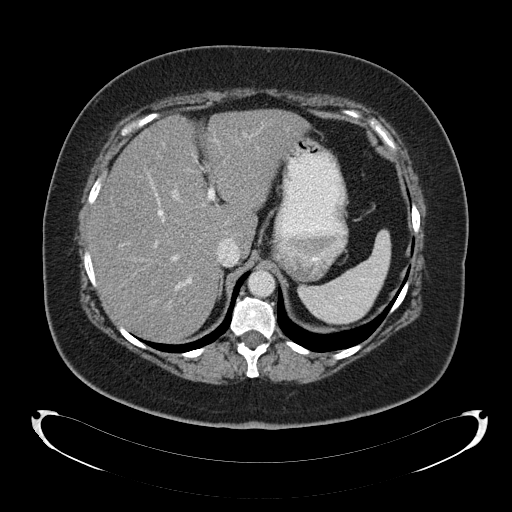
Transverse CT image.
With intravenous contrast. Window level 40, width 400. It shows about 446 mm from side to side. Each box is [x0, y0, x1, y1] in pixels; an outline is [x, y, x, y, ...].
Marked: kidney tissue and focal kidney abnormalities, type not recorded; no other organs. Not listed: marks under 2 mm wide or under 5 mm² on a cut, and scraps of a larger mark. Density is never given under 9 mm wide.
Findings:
No kidney is on this slice, which lies about 3 cm above the level of the kidneys.